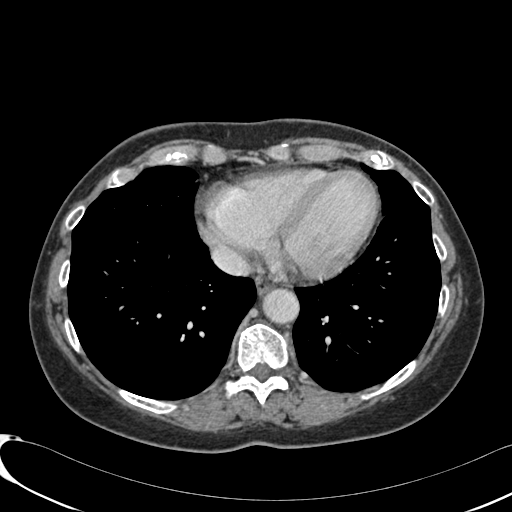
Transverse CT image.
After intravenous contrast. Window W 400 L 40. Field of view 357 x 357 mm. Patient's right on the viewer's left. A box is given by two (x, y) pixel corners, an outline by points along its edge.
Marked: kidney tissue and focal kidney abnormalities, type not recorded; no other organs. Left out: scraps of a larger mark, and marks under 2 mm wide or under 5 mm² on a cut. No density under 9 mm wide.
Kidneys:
No kidney is on this slice, which lies about 7 cm above the level of the kidneys.